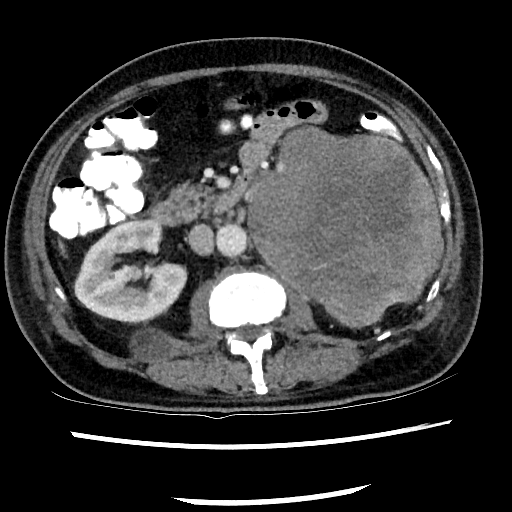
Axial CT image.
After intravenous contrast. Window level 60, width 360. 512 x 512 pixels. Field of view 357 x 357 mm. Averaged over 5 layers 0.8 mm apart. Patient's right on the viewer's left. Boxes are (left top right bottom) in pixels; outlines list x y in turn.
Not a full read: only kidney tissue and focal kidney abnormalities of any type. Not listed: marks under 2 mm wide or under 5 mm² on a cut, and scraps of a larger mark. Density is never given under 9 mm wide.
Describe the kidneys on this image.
The right renal parenchyma is at (73 219 188 325); the slice crosses its mid portion. On the left, this cut meets only the focal abnormality; it joins the kidney tissue on other slices.
Focal abnormality of the right kidney, lateral part, 5 x 4 mm, at (107 273 116 280). 148 x 126 mm focal abnormality of the left kidney, outline (302 127 313 127 314 129 326 132 328 134 336 134 345 137 388 137 397 141 406 148 416 160 420 168 421 174 428 184 434 197 438 213 440 216 441 231 444 242 444 253 442 254 442 258 439 261 436 271 424 289 422 296 418 297 421 297 419 302 412 304 395 304 387 310 379 322 372 326 365 326 363 328 348 327 341 323 322 304 317 304 309 297 300 295 294 291 273 271 264 258 254 238 247 210 248 197 253 184 261 173 268 171 276 166 278 152 285 138 292 131); about 50 HU inside.
Summary: two marked focal abnormalities, the largest 148 x 126 mm on the left.